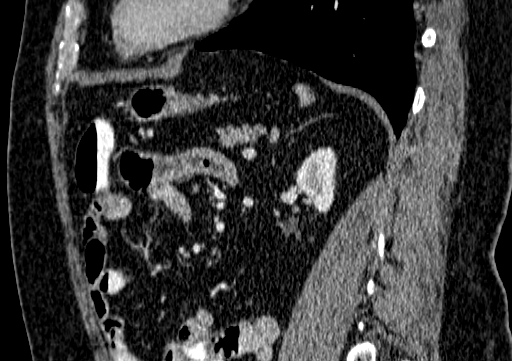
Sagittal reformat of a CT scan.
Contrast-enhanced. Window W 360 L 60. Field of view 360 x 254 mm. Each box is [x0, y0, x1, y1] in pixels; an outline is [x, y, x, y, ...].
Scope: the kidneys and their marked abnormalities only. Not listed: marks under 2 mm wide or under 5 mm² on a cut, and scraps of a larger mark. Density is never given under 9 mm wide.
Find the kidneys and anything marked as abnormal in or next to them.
Left kidney tissue: outline [317, 149, 330, 149, 336, 158, 336, 162, 334, 164, 333, 176, 333, 200, 331, 202, 330, 207, 324, 211, 317, 209, 313, 202, 307, 198, 302, 189, 297, 187, 297, 173, 300, 170, 300, 167, 304, 160].
No focal abnormality is marked in the left kidney on this image.